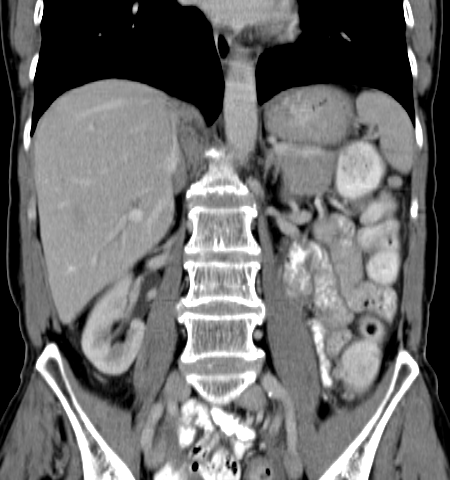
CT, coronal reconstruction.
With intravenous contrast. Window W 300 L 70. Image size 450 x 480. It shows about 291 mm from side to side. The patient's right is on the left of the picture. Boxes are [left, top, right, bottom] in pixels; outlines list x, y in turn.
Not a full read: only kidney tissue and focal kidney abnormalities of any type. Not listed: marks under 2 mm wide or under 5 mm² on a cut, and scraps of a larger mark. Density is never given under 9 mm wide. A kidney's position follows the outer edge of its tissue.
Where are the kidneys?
Right kidney tissue: outline [126, 274, 131, 274, 133, 277, 130, 295, 132, 297, 136, 297, 137, 302, 133, 308, 130, 318, 127, 320, 118, 321, 113, 326, 113, 340, 117, 343, 122, 342, 126, 337, 131, 321, 142, 320, 145, 325, 143, 345, 139, 356, 123, 375, 106, 376, 101, 371, 99, 371, 86, 357, 82, 347, 83, 332, 88, 316, 94, 304, 113, 283]. Left kidney tissue: in two parts, [283, 188, 299, 206] and [311, 219, 335, 239].
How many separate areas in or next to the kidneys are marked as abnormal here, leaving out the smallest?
None.
No focal abnormality is marked in either kidney on this image.